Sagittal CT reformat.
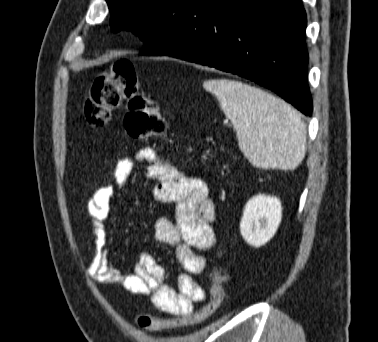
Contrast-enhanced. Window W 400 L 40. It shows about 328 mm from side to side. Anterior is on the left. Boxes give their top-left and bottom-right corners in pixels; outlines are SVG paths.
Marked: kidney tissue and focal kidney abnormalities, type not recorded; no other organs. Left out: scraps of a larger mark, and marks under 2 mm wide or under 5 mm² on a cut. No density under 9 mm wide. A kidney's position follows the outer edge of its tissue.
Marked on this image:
Left kidney tissue: x1=238 y1=192 x2=284 y2=248.
The left kidney shows no marked abnormality here.